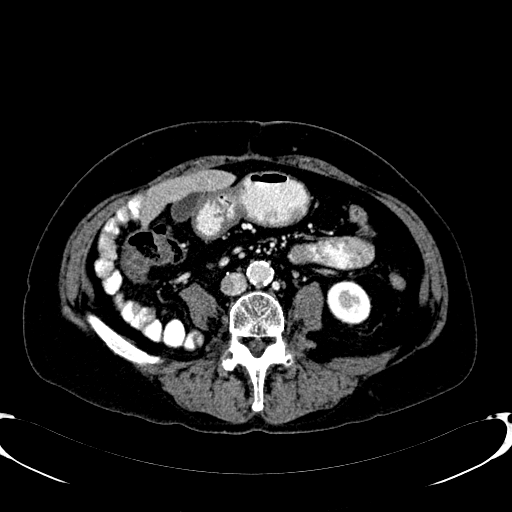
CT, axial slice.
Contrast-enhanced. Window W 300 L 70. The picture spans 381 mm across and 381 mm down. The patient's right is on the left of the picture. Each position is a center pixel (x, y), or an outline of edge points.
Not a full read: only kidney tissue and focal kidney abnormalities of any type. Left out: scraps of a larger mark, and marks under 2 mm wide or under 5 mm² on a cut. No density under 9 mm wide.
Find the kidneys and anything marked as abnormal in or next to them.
The right kidney is not seen on this cut. Left kidney tissue: outline (340, 282) (353, 282) (354, 284) (359, 285) (367, 294) (368, 299) (370, 300) (370, 312) (368, 313) (368, 316) (360, 323) (352, 324) (341, 320) (332, 312) (331, 307) (329, 306) (329, 290) (336, 284) (339, 284), cut through its lower pole.
No focal abnormality is marked in the left kidney on this image.